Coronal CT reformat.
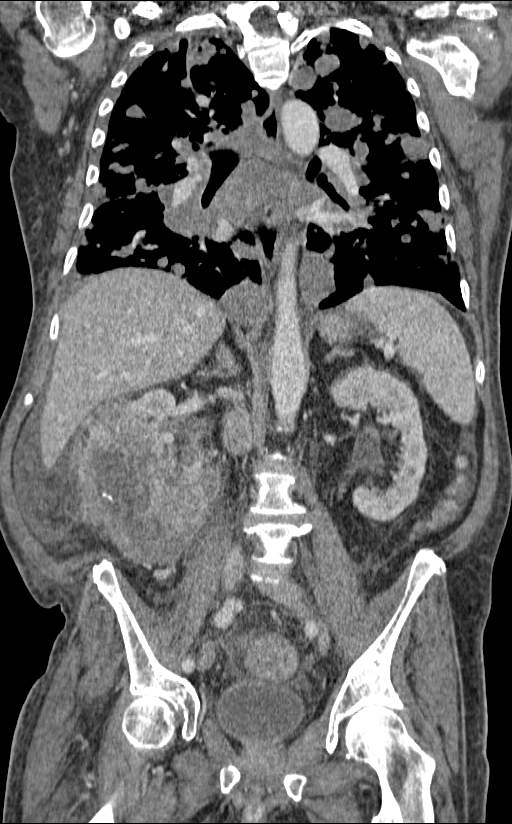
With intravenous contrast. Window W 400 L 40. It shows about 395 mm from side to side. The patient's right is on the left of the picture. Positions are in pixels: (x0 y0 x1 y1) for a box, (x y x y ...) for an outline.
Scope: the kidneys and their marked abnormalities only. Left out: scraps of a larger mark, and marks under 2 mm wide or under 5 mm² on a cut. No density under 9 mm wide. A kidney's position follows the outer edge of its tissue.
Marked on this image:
Right kidney tissue: in two parts, outline (153 389 166 389 171 393 175 401 174 408 165 416 159 417 158 416 156 418 152 418 148 422 150 424 156 424 160 426 164 431 163 432 158 430 154 430 152 428 148 428 146 426 144 420 147 419 147 416 144 413 131 410 132 402 136 401 148 391 151 391) and outline (178 451 182 451 186 455 198 455 200 457 208 457 209 461 208 463 204 461 178 461 177 459 178 458 177 454). Left kidney tissue: outline (360 366 373 367 381 371 388 371 396 379 400 379 403 383 410 387 419 403 420 417 423 422 424 440 426 448 428 450 428 457 425 464 423 480 420 483 419 491 413 502 402 513 391 521 375 521 363 515 354 503 353 492 360 484 365 484 368 488 376 492 379 496 382 496 393 485 393 477 394 474 398 471 398 463 401 459 401 435 399 431 386 416 389 413 387 410 384 410 379 406 375 408 370 403 369 403 367 406 362 406 360 408 342 408 334 404 331 395 331 387 334 381 342 375 345 375 351 369).
[{"finding": "lesion", "kidney": "right", "size": "137 x 117 mm", "density": "attenuation near 50 HU, hypodense to the adjacent parenchyma (75 HU)", "location": "outline (108 397 123 397 128 401 132 401 132 410 144 412 148 415 148 419 144 420 143 421 146 422 146 424 150 428 154 428 162 432 171 432 174 436 174 443 170 443 168 445 171 447 179 449 177 453 179 455 179 461 206 461 210 467 222 473 220 477 222 479 217 487 217 488 220 492 216 495 217 496 219 496 220 501 216 506 219 509 217 509 205 518 208 520 206 524 206 533 196 542 190 546 187 546 185 548 184 554 179 556 175 562 161 562 159 564 151 564 149 566 143 566 141 564 133 564 129 558 127 558 121 552 116 550 116 546 108 538 104 531 97 531 93 525 84 523 76 519 77 515 74 513 74 510 84 500 83 495 81 493 82 490 80 488 82 480 78 478 80 474 72 466 73 462 71 460 71 456 73 454 72 449 75 446 74 441 78 438 77 436 80 434 79 430 86 426 84 425 89 419 92 415 91 414 102 401)"}]
No focal abnormality is marked in the left kidney on this image.